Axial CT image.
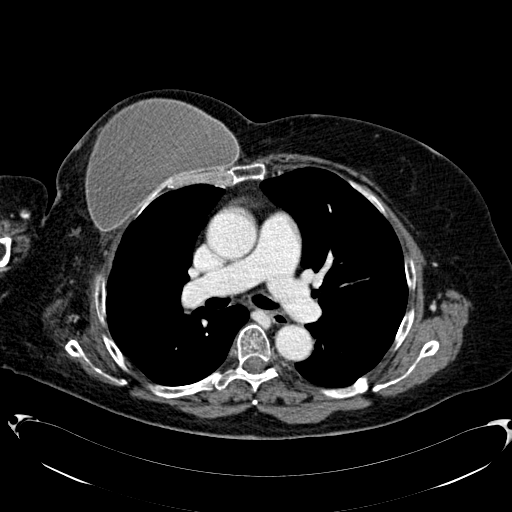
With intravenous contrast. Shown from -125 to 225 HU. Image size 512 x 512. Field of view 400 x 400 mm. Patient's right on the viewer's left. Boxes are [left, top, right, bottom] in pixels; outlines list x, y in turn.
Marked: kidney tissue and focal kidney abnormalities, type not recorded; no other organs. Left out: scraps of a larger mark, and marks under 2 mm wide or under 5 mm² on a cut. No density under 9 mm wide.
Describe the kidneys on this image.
No kidney is on this slice, which lies roughly 16 cm above the level of the kidneys.